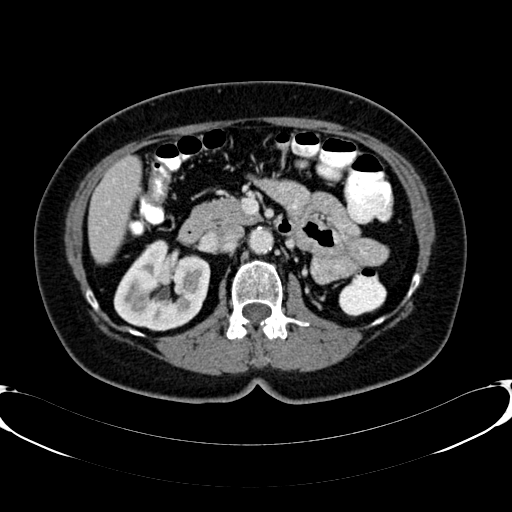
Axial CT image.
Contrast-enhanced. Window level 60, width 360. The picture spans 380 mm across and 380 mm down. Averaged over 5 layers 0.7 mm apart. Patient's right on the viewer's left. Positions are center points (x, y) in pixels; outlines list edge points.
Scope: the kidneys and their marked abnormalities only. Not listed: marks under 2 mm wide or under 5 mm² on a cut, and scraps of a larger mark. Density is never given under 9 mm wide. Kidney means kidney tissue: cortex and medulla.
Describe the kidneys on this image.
Right kidney tissue: outline (156, 241) (165, 242) (167, 245) (167, 252) (160, 273) (160, 278) (155, 285) (155, 288) (150, 293) (154, 299) (162, 303) (171, 304) (180, 297) (174, 292) (174, 268) (179, 259) (186, 257) (188, 255) (193, 255) (203, 259) (210, 267) (209, 289) (202, 308) (197, 315) (188, 322) (176, 329) (169, 331) (154, 331) (134, 326) (123, 319) (116, 312) (114, 304) (115, 293) (118, 288) (118, 284) (128, 268) (142, 251). There is no left kidney.
No focal lesion is recorded in the right kidney on this cut.